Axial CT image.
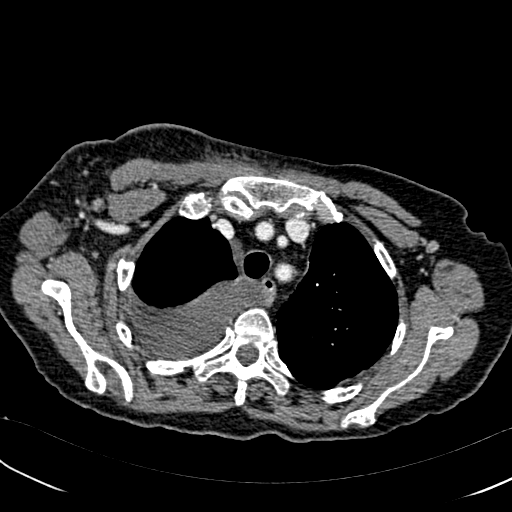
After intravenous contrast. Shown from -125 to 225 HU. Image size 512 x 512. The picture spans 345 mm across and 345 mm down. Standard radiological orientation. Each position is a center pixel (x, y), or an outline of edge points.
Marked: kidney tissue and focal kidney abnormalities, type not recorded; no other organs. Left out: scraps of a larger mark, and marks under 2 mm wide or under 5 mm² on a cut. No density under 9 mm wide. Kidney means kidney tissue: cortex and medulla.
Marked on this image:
This slice is about 21 cm above the level of the kidney and shows no kidney.